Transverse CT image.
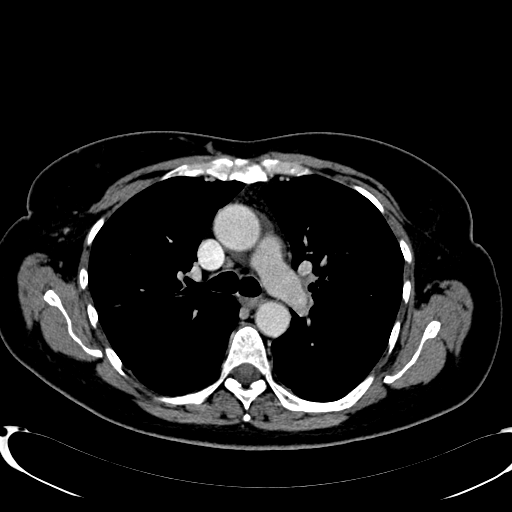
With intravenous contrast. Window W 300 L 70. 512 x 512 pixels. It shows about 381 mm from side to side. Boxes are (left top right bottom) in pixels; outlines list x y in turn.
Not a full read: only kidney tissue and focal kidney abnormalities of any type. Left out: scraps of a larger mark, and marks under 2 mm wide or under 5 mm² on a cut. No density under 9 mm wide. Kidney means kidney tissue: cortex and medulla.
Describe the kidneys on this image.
This slice is about 16 cm above the level of the kidneys and shows no kidney.